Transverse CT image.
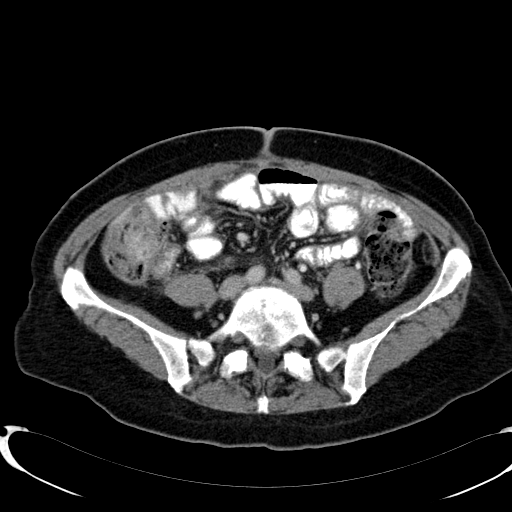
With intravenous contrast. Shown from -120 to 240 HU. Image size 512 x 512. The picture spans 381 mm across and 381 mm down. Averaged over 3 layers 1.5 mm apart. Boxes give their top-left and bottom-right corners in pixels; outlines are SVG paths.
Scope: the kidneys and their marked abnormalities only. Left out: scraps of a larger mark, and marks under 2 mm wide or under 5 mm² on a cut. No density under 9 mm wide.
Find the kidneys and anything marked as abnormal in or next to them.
This slice is about 4 cm below the level of the kidneys and shows no kidney.